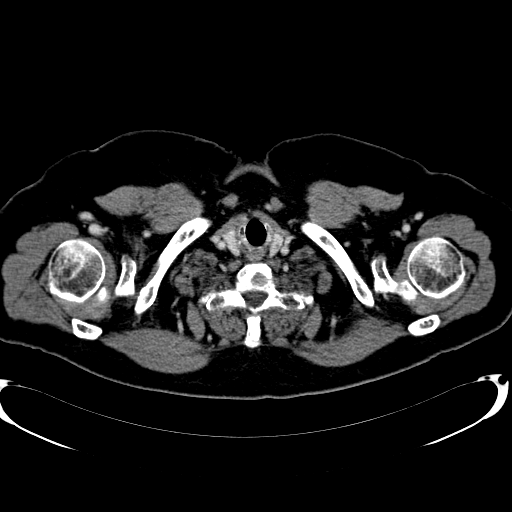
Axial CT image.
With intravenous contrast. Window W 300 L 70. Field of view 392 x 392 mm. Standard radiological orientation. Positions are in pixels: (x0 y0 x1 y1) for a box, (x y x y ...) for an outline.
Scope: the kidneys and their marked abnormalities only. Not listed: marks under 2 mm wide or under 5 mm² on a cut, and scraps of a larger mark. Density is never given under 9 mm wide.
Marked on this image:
The slice lies above the level of the kidneys, by roughly 23 cm; no kidney tissue is cut.